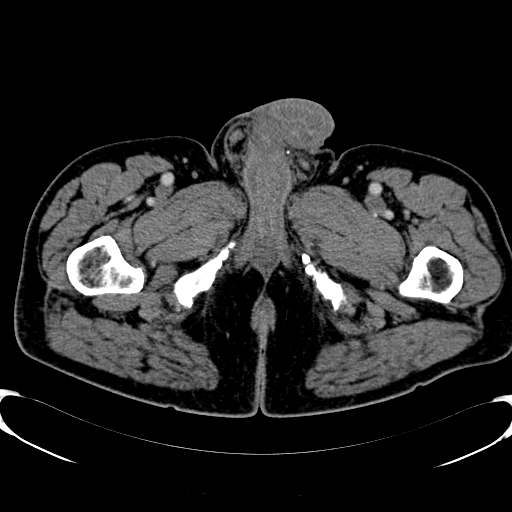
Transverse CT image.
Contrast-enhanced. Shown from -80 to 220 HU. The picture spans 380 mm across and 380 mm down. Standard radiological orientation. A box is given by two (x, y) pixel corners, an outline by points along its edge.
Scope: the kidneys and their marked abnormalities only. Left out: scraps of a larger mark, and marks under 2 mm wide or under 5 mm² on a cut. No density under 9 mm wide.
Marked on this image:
This slice is roughly 24 cm below the level of the kidneys and shows no kidney.